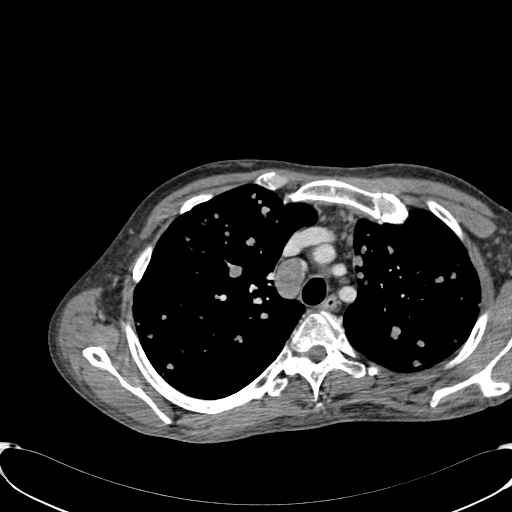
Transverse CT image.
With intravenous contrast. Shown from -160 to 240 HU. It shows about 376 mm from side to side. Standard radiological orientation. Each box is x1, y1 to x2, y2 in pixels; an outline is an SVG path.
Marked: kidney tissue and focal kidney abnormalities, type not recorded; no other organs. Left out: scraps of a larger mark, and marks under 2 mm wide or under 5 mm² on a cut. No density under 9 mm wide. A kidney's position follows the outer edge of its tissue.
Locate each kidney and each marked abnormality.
No kidney is on this slice, which lies about 20 cm above the level of the kidneys.